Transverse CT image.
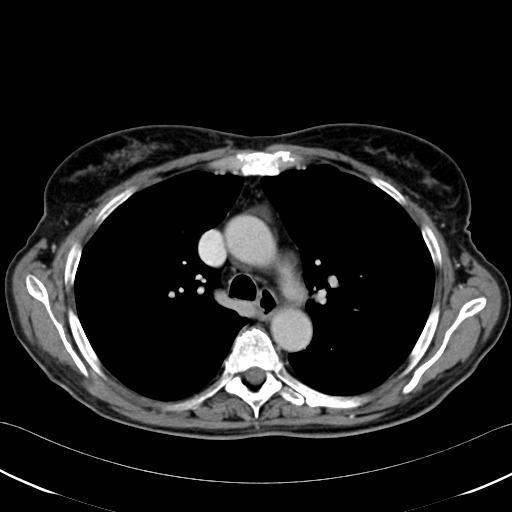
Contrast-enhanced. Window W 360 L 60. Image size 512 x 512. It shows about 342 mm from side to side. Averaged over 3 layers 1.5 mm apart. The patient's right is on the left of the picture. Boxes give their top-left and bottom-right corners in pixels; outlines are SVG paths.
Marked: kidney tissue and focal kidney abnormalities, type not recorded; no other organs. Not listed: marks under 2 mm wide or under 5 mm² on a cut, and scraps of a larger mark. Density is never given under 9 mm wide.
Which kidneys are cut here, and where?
This slice is roughly 18 cm above the level of the kidneys and shows no kidney.
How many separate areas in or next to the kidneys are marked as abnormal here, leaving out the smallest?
None.